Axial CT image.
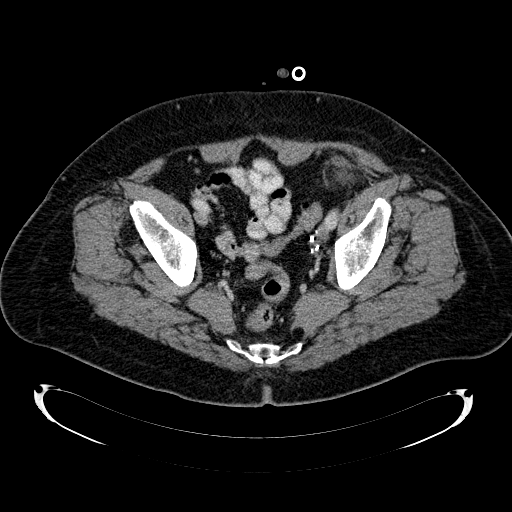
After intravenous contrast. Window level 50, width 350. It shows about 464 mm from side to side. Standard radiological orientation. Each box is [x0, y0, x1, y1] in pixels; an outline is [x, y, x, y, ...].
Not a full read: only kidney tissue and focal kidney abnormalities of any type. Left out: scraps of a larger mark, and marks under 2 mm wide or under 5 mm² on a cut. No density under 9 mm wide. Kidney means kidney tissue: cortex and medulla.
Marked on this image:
The slice lies below the level of the kidneys, by roughly 15 cm; no kidney tissue is cut.